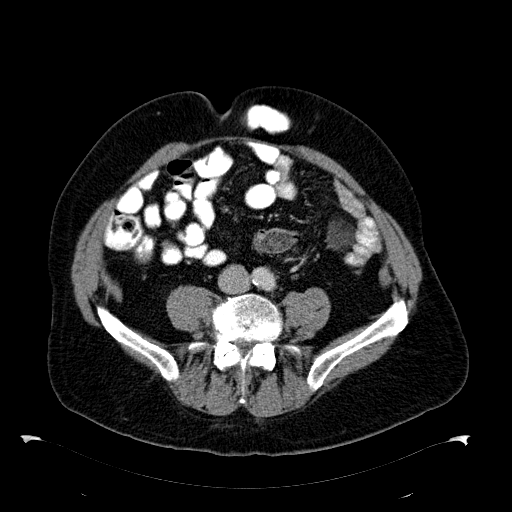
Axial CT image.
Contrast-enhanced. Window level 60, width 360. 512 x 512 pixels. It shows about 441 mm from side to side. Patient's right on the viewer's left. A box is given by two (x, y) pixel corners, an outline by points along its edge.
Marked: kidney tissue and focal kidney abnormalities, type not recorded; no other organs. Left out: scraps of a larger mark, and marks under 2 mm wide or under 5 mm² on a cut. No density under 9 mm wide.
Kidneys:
The slice lies below the level of the kidneys, by roughly 5 cm; no kidney tissue is cut.